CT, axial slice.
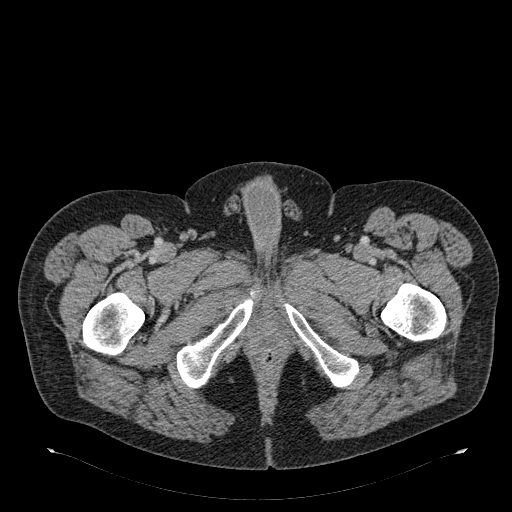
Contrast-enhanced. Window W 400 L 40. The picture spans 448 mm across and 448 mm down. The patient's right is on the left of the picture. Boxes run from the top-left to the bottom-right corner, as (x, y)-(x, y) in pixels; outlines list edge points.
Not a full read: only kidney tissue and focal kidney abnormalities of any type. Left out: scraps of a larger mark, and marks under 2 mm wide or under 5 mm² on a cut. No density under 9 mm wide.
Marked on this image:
The slice lies below the level of the kidneys, by roughly 27 cm; no kidney tissue is cut.